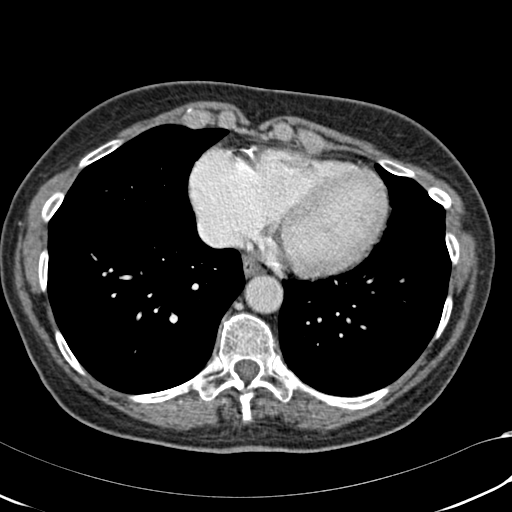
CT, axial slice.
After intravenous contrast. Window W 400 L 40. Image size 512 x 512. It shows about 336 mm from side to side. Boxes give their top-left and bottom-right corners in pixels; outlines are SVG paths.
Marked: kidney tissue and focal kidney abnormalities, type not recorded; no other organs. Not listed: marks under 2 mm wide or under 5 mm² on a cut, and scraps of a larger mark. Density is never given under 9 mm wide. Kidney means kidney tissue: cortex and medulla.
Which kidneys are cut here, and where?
This slice is roughly 7 cm above the level of the kidneys and shows no kidney.
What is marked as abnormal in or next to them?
None.